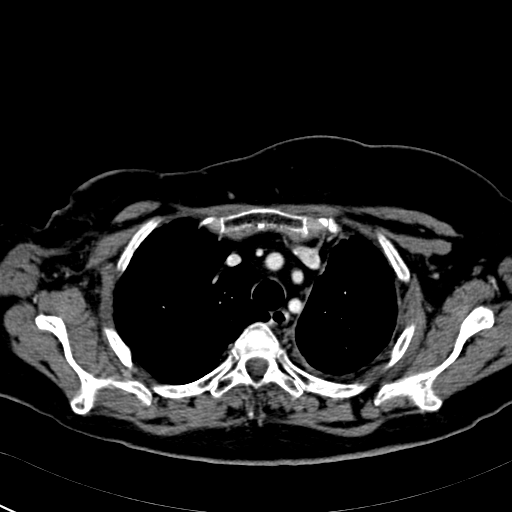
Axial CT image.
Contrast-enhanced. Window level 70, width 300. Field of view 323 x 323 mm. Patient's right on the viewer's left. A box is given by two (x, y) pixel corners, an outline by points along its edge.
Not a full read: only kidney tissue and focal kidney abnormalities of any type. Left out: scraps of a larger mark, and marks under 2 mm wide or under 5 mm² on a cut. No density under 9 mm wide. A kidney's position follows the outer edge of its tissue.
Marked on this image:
No kidney is on this slice, which lies about 21 cm above the level of the kidneys.